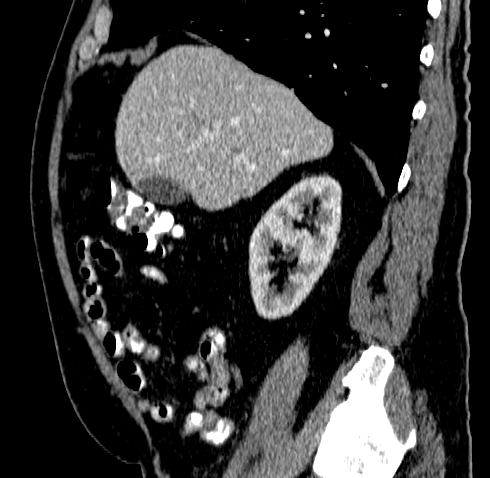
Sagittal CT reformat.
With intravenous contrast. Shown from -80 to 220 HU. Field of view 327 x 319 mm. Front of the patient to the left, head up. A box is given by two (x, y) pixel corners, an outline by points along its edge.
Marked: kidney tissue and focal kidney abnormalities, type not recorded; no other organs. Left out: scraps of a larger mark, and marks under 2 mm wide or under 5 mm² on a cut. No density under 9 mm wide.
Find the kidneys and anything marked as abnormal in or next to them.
The right renal parenchyma is at (247, 173)-(344, 321).
No focal abnormality is marked in the right kidney on this image.